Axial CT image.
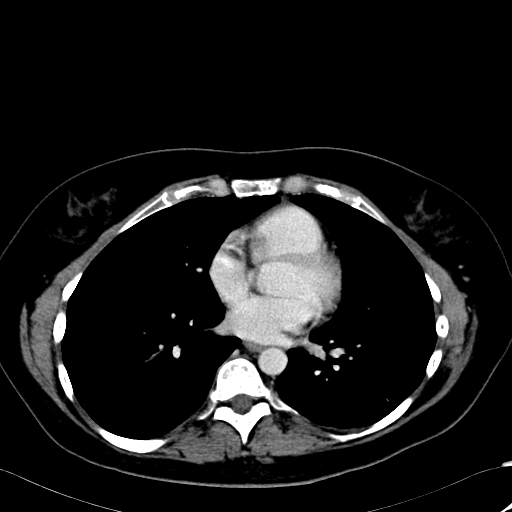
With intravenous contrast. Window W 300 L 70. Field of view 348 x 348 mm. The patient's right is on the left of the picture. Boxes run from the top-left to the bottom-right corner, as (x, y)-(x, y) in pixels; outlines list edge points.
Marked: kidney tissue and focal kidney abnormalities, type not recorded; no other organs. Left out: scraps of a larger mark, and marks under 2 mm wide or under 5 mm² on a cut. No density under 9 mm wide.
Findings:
No kidney is on this slice, which lies roughly 10 cm above the level of the kidneys.